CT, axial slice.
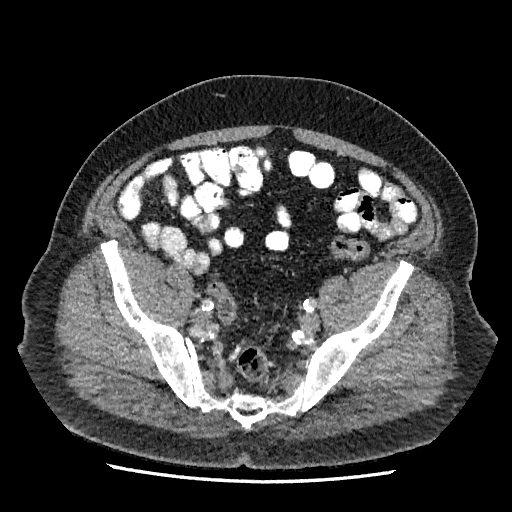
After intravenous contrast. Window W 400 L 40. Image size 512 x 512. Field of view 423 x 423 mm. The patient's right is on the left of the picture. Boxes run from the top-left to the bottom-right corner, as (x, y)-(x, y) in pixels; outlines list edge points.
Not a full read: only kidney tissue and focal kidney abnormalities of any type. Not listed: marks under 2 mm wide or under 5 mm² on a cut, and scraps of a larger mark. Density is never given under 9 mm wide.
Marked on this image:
The slice lies below the level of the kidneys, by roughly 7 cm; no kidney tissue is cut.